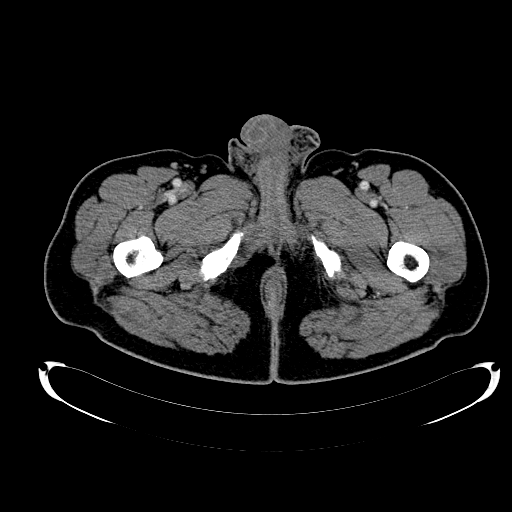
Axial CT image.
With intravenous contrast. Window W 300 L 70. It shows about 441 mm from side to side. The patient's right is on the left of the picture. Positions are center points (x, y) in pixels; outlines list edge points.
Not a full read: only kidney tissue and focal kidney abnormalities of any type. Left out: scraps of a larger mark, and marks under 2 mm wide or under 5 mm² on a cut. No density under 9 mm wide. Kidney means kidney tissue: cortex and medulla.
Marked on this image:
The slice lies below the level of the kidneys, by roughly 23 cm; no kidney tissue is cut.